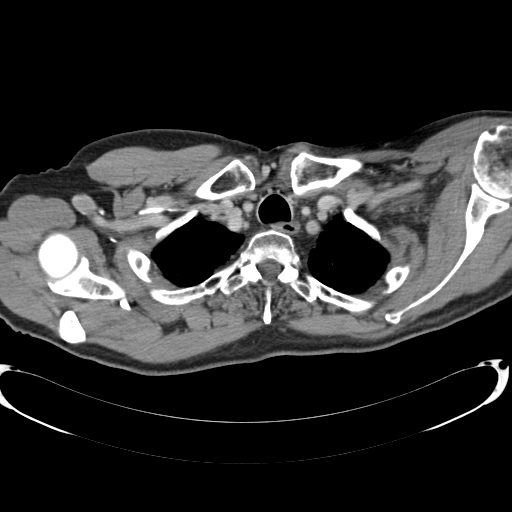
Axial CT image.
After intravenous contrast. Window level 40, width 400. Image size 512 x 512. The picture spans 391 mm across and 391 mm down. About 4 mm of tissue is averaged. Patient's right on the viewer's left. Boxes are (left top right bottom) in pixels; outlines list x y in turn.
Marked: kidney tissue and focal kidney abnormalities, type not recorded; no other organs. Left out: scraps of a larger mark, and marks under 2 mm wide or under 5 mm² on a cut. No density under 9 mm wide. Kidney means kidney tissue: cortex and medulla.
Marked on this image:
The slice lies above the level of the kidneys, by roughly 27 cm; no kidney tissue is cut.